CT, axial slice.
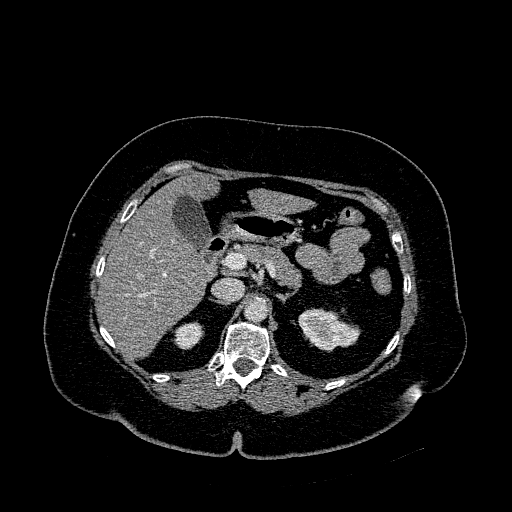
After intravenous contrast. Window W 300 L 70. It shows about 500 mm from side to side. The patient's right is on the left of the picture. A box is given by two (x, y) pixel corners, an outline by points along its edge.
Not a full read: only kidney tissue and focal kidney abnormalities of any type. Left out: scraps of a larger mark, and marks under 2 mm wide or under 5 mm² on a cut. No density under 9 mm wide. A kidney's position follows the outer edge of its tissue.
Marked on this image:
Right kidney tissue: (174, 322)-(204, 351), cut through its upper pole. Left kidney (297, 308)-(361, 352), cut through its upper pole.
No focal abnormality is marked in either kidney on this image.